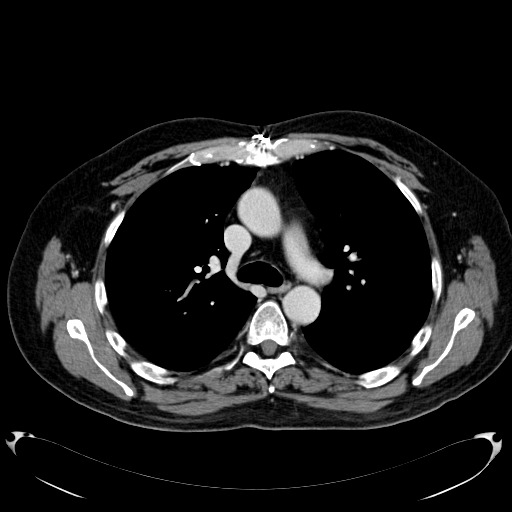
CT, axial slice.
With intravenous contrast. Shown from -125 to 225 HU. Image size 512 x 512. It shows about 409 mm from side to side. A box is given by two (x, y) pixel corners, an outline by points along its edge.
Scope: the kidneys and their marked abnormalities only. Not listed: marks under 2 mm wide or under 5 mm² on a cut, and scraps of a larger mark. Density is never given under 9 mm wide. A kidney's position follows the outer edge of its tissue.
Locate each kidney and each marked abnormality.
The slice lies above the level of the kidneys, by roughly 15 cm; no kidney tissue is cut.